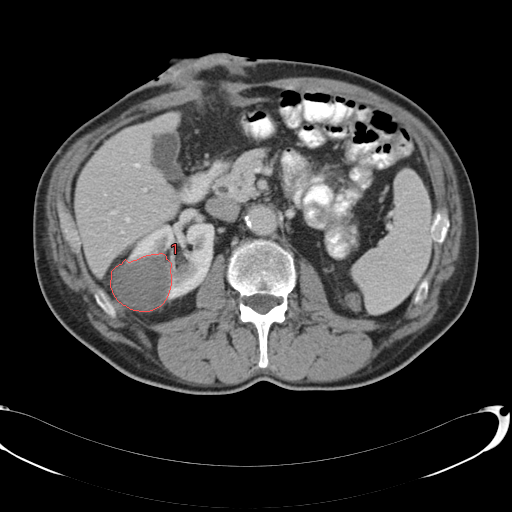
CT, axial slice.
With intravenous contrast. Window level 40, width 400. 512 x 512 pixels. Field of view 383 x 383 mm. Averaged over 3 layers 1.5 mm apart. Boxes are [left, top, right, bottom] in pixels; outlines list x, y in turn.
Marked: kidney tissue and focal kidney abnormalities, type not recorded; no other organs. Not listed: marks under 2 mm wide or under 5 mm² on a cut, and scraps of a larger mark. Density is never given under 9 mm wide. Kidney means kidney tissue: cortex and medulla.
Right kidney tissue: outline [199, 222, 210, 223, 214, 226, 215, 231, 213, 259, 211, 260, 209, 270, 207, 271, 205, 278, 194, 290, 188, 291, 187, 293, 180, 295, 179, 297, 176, 297, 170, 305, 163, 309, 153, 309, 160, 305, 167, 295, 170, 285, 170, 265, 182, 265, 186, 261, 186, 258, 188, 257, 186, 253, 192, 253, 194, 248, 192, 246, 188, 245, 184, 247, 179, 245, 166, 257, 164, 255, 152, 256, 131, 264, 127, 263, 128, 260, 126, 259, 128, 255, 132, 253, 136, 245, 142, 239, 145, 238, 147, 235, 153, 233, 154, 231, 161, 229, 163, 226, 176, 226, 179, 229, 182, 229, 182, 232, 185, 235, 190, 226]. No left kidney on this image.
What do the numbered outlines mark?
1. The right kidney has a focal lesion of 4.8 x 4.2 cm, posterolateral part, about 35 HU inside, lower than the kidney tissue beside it (about 100 HU).